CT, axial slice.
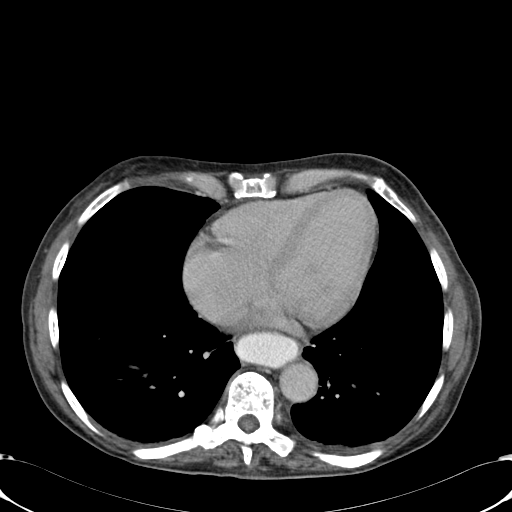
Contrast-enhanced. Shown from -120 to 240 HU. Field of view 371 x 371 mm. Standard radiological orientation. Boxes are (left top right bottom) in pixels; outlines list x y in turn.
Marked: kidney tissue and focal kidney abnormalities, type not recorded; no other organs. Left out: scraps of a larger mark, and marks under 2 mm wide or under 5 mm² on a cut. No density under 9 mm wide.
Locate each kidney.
The slice lies above the level of the kidneys, by roughly 12 cm; no kidney tissue is cut.
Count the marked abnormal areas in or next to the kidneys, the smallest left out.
None.